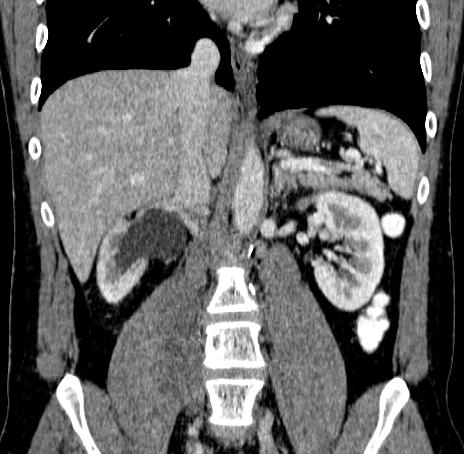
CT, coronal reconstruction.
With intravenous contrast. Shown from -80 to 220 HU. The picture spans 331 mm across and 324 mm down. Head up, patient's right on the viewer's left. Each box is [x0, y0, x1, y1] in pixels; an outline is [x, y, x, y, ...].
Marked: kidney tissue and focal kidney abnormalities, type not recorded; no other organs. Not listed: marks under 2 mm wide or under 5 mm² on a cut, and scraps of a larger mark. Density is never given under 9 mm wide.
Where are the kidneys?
Right kidney tissue: outline [118, 219, 125, 219, 127, 223, 127, 238, 125, 243, 121, 247, 121, 249, 123, 251, 120, 255, 116, 256, 126, 263, 128, 263, 133, 259, 139, 259, 142, 255, 147, 257, 147, 261, 146, 269, 143, 272, 137, 286, 117, 304, 110, 303, 103, 297, 100, 292, 99, 286, 97, 284, 97, 265, 99, 262, 100, 247, 110, 229, 116, 224]. Left kidney tissue: outline [329, 191, 335, 191, 340, 194, 347, 194, 353, 198, 360, 198, 369, 206, 371, 206, 374, 209, 375, 213, 378, 215, 378, 226, 382, 238, 384, 240, 384, 273, 382, 275, 381, 281, 367, 303, 357, 311, 340, 311, 337, 307, 335, 307, 320, 290, 315, 278, 315, 267, 317, 263, 329, 263, 334, 269, 338, 269, 340, 265, 346, 265, 348, 263, 351, 259, 351, 256, 345, 252, 337, 252, 336, 247, 339, 246, 341, 243, 332, 239, 332, 235, 327, 231, 327, 228, 321, 220, 316, 210, 316, 206, 314, 204, 312, 204, 309, 208, 305, 210, 298, 210, 297, 207, 302, 200, 309, 198, 311, 196, 318, 196].
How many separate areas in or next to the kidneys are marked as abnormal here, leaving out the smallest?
None.
No focal abnormality is marked in either kidney on this image.